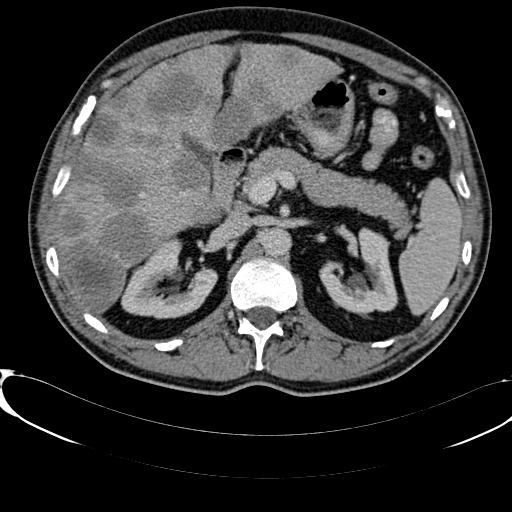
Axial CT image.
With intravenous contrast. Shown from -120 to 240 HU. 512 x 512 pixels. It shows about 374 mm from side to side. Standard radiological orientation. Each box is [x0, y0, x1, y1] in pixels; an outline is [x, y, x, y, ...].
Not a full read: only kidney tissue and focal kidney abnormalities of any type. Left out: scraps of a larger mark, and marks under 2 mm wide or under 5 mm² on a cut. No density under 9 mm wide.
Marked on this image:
Right kidney tissue: outline [174, 241, 178, 241, 181, 245, 177, 260, 178, 266, 171, 275, 167, 277, 167, 275, 166, 277, 158, 281, 153, 286, 153, 289, 155, 290, 156, 295, 158, 297, 164, 298, 177, 296, 178, 294, 184, 294, 192, 289, 194, 282, 196, 281, 196, 275, 203, 268, 211, 268, 213, 271, 216, 272, 218, 278, 211, 292, 205, 298, 203, 304, 199, 308, 190, 312, 189, 314, 172, 318, 158, 318, 152, 315, 149, 316, 127, 312, 123, 308, 122, 304, 123, 294, 125, 293, 127, 286, 129, 285, 131, 278, 133, 277, 134, 272, 138, 268, 143, 267, 148, 262, 149, 259, 163, 246]. Left kidney [318, 228, 399, 315].
The right kidney has a lesion of 11 by 11 mm, anteromedial part, at [168, 265, 185, 283]; average density 15 HU, close to water in density.
No focal abnormality is marked in the left kidney on this image.